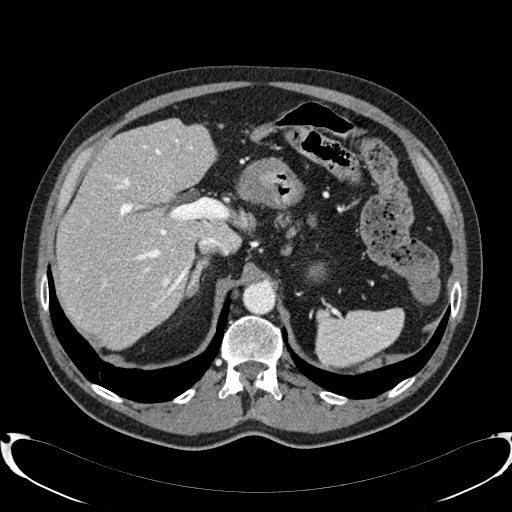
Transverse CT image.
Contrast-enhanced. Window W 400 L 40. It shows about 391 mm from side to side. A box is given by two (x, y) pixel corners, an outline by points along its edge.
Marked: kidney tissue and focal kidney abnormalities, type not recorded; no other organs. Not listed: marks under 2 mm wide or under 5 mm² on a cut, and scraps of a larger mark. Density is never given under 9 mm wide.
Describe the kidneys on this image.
No kidney is on this slice, which lies less than 3 cm above the level of the kidney.